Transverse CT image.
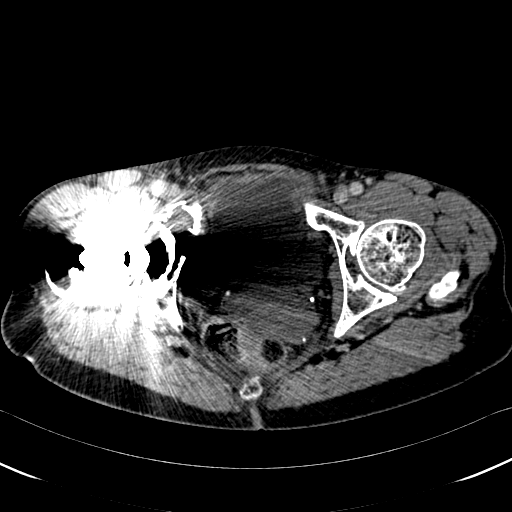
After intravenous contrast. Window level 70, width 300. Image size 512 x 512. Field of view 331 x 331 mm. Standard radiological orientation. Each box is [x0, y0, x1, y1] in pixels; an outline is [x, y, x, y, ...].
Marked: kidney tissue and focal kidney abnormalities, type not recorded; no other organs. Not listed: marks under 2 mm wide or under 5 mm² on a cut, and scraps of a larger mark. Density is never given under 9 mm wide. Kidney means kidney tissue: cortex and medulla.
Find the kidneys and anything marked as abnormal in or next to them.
The slice lies below the level of the kidneys, by about 11 cm; no kidney tissue is cut.